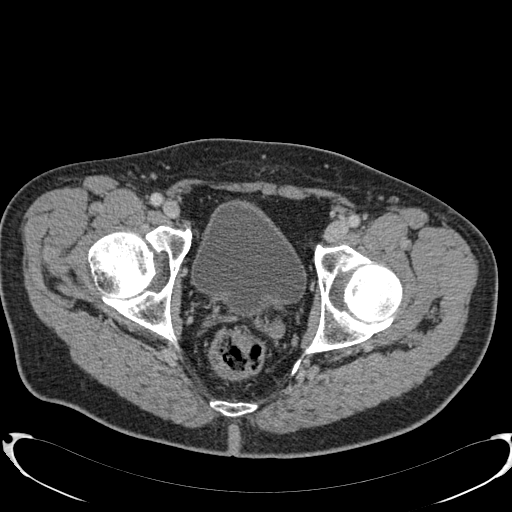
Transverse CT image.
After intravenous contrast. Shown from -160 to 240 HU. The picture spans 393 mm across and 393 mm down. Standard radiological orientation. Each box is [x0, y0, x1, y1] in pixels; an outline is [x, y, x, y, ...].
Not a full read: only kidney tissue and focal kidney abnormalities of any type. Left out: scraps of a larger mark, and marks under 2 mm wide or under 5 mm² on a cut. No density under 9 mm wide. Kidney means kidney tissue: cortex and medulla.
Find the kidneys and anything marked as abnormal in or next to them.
This slice is about 16 cm below the level of the kidneys and shows no kidney.